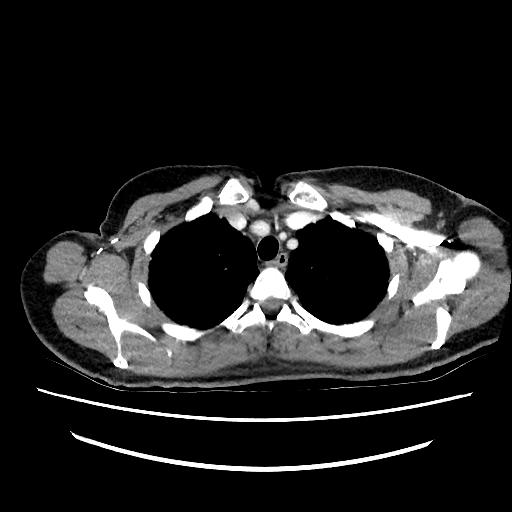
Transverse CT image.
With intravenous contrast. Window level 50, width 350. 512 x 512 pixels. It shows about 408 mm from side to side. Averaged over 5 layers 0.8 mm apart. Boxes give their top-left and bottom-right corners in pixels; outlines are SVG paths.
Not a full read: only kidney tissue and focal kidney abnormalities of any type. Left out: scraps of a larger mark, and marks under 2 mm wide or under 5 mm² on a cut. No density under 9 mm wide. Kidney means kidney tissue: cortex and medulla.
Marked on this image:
This slice is about 23 cm above the level of the kidneys and shows no kidney.